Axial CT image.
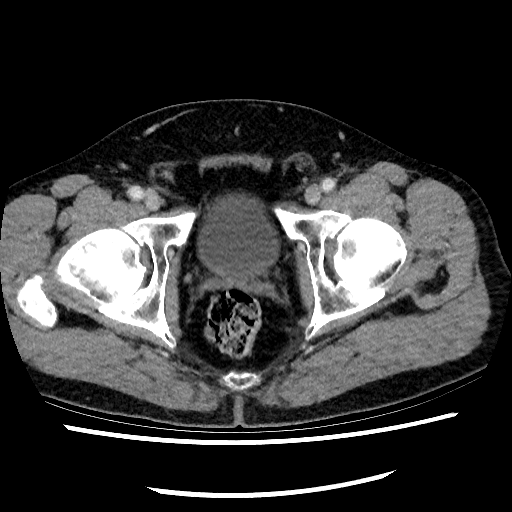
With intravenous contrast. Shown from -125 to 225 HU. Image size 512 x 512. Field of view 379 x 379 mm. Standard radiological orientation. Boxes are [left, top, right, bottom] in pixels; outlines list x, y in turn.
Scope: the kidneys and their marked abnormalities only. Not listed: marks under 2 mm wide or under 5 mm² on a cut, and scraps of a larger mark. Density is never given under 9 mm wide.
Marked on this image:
The slice lies below the level of the kidneys, by roughly 18 cm; no kidney tissue is cut.